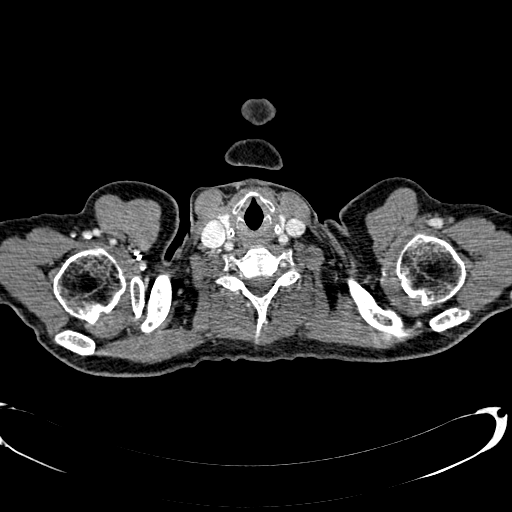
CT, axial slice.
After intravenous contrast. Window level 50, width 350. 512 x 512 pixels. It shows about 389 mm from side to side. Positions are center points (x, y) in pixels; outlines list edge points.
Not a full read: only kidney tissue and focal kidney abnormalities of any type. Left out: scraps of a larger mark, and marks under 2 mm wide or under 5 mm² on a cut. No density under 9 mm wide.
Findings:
This slice is roughly 30 cm above the level of the kidney and shows no kidney.